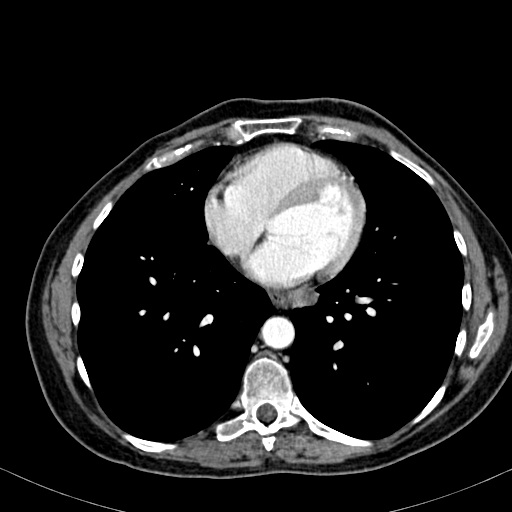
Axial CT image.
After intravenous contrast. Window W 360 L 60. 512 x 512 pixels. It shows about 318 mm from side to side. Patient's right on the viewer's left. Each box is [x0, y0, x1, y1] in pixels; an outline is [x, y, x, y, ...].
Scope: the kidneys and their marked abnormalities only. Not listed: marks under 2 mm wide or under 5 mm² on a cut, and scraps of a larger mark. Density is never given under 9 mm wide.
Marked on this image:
This slice is roughly 9 cm above the level of the kidneys and shows no kidney.